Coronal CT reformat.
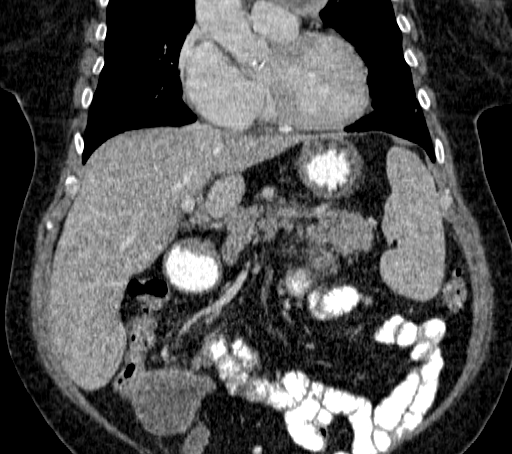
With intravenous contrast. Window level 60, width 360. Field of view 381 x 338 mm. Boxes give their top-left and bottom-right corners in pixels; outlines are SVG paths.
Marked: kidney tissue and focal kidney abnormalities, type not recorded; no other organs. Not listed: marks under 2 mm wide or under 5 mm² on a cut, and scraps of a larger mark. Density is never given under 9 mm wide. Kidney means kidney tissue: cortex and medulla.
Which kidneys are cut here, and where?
The right kidney is not seen on this cut. No left kidney tissue is outlined on this cut, only the mass.
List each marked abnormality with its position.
20 x 12 mm mass next to the left kidney, at x1=307 y1=251 x2=337 y2=269; more likely adrenal than renal; average density 50 HU.